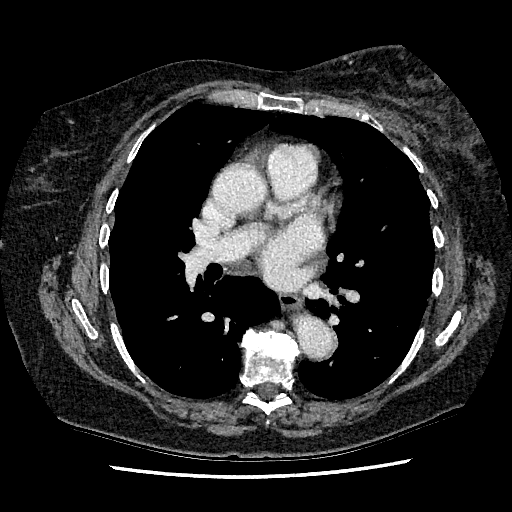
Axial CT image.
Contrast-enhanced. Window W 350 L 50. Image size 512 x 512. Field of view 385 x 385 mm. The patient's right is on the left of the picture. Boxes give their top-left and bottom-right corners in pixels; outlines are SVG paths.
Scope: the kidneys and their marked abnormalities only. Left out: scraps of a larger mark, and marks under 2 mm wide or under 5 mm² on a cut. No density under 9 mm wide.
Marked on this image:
This slice is about 8 cm above the level of the kidneys and shows no kidney.